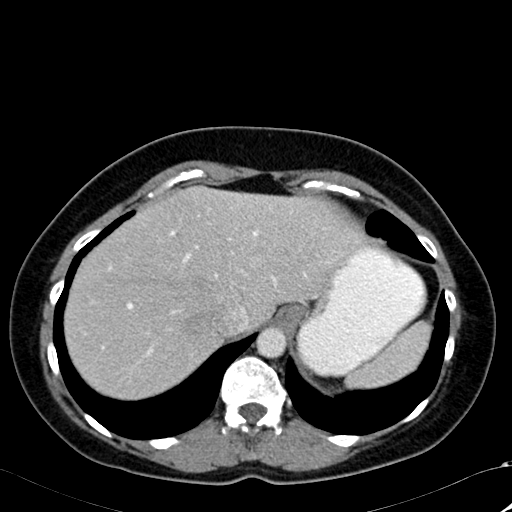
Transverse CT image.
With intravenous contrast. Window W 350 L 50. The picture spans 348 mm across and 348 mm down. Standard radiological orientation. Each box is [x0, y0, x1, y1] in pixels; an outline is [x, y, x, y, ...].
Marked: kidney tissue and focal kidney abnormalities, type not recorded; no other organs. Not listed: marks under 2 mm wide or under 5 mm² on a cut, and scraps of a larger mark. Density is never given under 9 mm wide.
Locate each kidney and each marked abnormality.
This slice is less than 3 cm above the level of the kidneys and shows no kidney.